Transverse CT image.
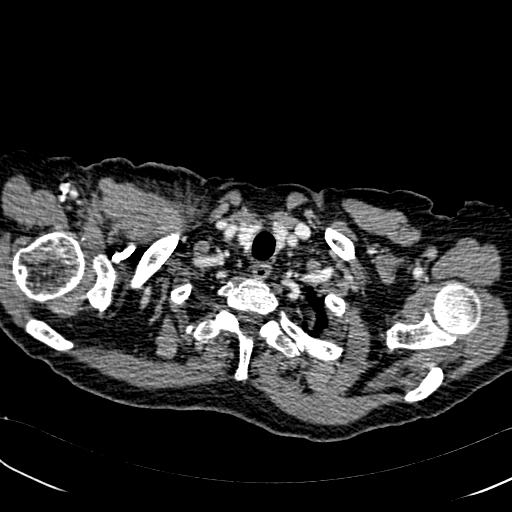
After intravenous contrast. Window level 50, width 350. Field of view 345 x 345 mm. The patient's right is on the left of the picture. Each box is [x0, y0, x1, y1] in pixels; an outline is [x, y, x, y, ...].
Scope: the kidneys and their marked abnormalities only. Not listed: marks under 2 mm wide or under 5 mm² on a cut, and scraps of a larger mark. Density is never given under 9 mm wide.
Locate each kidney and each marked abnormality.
The slice lies above the level of the kidney, by roughly 25 cm; no kidney tissue is cut.